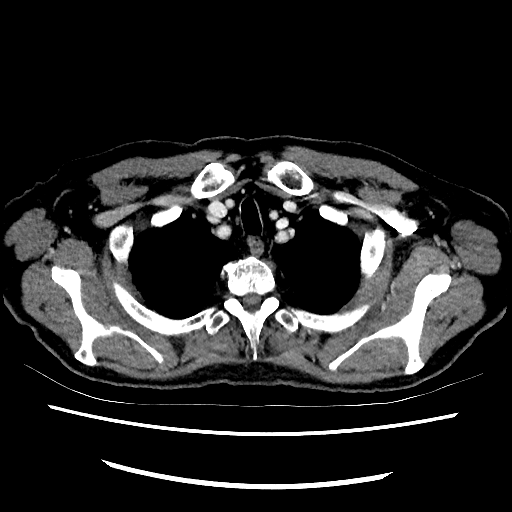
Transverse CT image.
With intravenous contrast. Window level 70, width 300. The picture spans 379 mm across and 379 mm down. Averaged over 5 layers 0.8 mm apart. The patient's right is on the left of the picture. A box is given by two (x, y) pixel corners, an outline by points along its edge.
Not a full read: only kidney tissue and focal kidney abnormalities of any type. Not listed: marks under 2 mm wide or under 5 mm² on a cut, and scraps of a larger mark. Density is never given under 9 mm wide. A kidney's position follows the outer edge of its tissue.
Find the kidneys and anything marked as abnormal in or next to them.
No kidney is on this slice, which lies about 26 cm above the level of the kidneys.